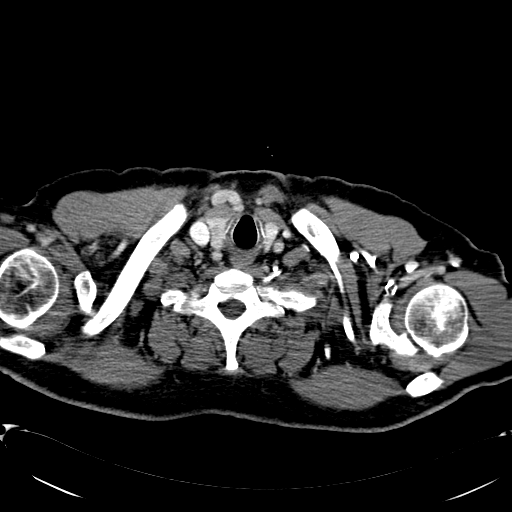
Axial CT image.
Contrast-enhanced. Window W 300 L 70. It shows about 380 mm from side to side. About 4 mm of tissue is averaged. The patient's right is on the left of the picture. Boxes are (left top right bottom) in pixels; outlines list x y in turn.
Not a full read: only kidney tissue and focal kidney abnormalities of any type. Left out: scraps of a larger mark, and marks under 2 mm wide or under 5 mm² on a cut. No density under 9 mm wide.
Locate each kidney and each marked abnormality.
No kidney is on this slice, which lies about 29 cm above the level of the kidney.